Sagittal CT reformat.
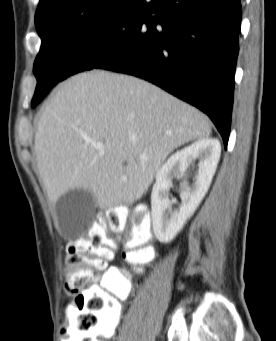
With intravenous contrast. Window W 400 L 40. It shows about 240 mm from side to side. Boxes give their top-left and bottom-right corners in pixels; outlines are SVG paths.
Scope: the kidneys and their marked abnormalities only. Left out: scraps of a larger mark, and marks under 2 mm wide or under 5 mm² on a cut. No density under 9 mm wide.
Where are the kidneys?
Right kidney tissue: outline M209 138L219 139L221 143L220 160L218 162L217 169L212 177L210 187L197 207L193 216L185 223L184 227L173 241L169 244L160 243L156 239L151 224V193L158 171L163 166L164 162L169 159L172 153L178 152L190 146L192 143Z.
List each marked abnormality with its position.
No lesion is recorded in the right kidney on this cut.